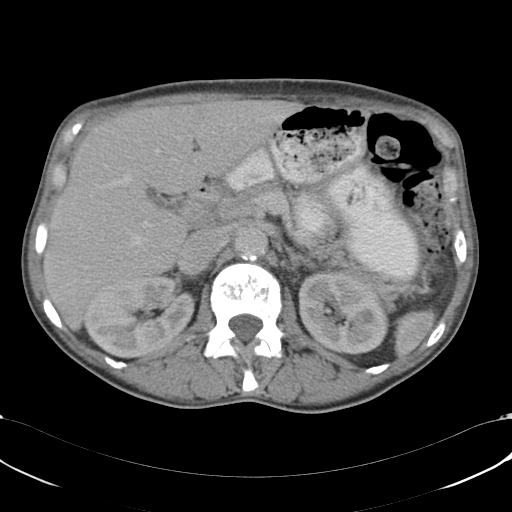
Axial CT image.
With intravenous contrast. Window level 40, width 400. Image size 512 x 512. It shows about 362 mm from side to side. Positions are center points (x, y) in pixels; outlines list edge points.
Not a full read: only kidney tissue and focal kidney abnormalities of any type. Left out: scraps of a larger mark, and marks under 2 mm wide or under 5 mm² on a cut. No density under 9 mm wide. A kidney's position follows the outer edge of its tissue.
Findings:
Right kidney tissue: outline (134, 277) (168, 277) (174, 280) (177, 283) (177, 288) (174, 291) (175, 292) (178, 295) (185, 292) (189, 293) (193, 298) (194, 309) (188, 324) (170, 345) (162, 350) (148, 355) (135, 358) (122, 358) (106, 352) (92, 340) (85, 325) (86, 308) (90, 300) (108, 285). Left kidney tissue: outline (324, 271) (333, 271) (356, 277) (370, 289) (379, 302) (387, 319) (387, 333) (381, 344) (378, 347) (371, 350) (371, 352) (352, 354) (332, 351) (319, 344) (306, 329) (299, 311) (300, 288) (302, 283) (310, 275), at the level of its upper pole.
[{"finding": "lesion", "kidney": "left", "site": "lateral part", "size": "1.0 x 0.8 cm", "location": "center (366, 316)"}]
The right kidney shows no marked lesion here.